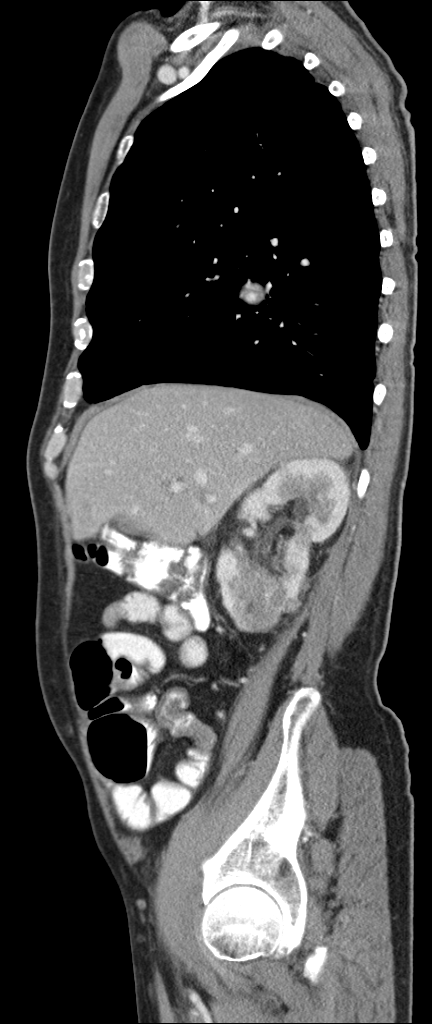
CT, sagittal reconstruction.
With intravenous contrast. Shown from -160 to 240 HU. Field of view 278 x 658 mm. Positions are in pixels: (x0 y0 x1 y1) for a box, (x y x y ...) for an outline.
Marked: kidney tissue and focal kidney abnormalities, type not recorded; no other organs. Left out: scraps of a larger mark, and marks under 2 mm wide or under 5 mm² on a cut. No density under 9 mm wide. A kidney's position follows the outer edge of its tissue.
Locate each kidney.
Right kidney tissue: in two parts, outline (224 552 231 553 239 561 245 564 241 574 246 576 246 583 242 585 232 585 230 586 235 590 241 591 241 594 237 598 239 603 235 606 231 614 226 610 223 603 221 586 218 580 217 573 218 558) and outline (294 460 327 460 337 464 344 476 349 481 350 491 346 514 342 522 323 541 318 543 312 543 309 546 308 570 302 580 301 591 299 593 299 600 287 597 288 585 286 582 279 580 279 576 285 572 283 569 284 557 292 535 292 529 303 521 306 517 308 507 307 504 302 500 293 499 285 504 274 507 270 514 270 518 268 520 261 521 248 520 243 510 248 499 267 482 271 475 278 470 282 464).
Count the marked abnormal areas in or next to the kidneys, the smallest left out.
One.
Abnormality of the right kidney, 51 by 45 mm, outline (273 557 278 560 278 568 273 569 269 566 265 566 264 567 267 569 270 575 275 575 282 581 288 583 287 587 289 591 287 596 289 598 295 598 299 604 297 606 289 607 286 611 283 612 275 625 268 632 243 631 238 628 231 612 234 606 239 601 237 596 241 592 233 590 230 586 245 583 246 577 240 574 243 568 248 565 248 562 252 561 255 564 262 565 265 562 269 562 270 558); average density 75 HU, lower than the kidney tissue beside it (about 135 HU).